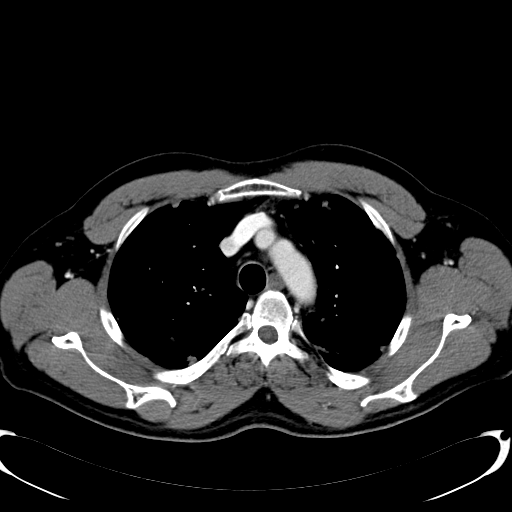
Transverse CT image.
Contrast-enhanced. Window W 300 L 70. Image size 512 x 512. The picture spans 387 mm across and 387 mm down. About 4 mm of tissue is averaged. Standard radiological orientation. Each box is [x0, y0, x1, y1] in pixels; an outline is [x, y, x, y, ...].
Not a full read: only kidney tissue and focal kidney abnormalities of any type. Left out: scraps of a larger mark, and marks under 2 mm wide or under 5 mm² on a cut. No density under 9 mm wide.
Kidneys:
The slice lies above the level of the kidney, by about 19 cm; no kidney tissue is cut.